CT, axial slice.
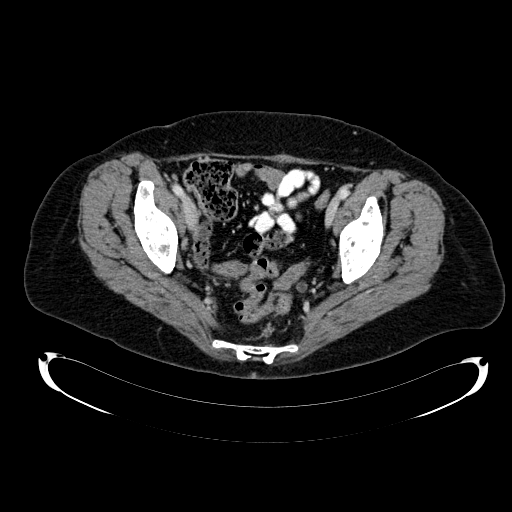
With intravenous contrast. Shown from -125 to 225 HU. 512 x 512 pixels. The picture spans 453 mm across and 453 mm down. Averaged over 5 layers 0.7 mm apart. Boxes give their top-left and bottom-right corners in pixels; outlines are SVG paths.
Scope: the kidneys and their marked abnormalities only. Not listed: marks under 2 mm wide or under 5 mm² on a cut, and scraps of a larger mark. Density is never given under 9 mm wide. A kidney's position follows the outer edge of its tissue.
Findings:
The slice lies below the level of the kidneys, by about 12 cm; no kidney tissue is cut.